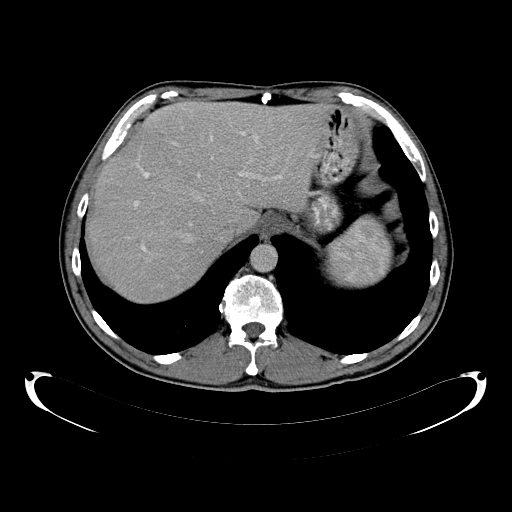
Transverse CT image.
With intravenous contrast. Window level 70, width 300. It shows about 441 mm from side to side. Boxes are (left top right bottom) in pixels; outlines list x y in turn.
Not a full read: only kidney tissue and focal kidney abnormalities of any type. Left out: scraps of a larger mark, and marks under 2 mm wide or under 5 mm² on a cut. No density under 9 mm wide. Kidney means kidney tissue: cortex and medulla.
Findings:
This slice is roughly 3 cm above the level of the kidneys and shows no kidney.